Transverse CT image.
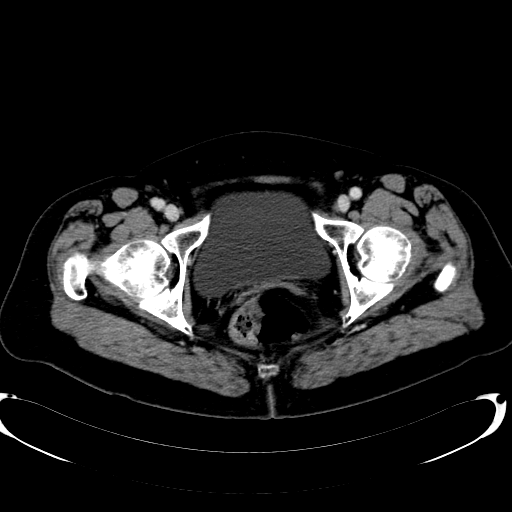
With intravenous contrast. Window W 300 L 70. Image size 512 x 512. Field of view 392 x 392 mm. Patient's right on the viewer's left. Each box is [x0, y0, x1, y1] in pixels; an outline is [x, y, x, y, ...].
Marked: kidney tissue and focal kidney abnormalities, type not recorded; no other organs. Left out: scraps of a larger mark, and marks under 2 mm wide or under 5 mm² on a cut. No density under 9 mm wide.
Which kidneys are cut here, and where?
No kidney is on this slice, which lies about 17 cm below the level of the kidneys.
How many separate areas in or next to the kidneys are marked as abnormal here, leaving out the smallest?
None.